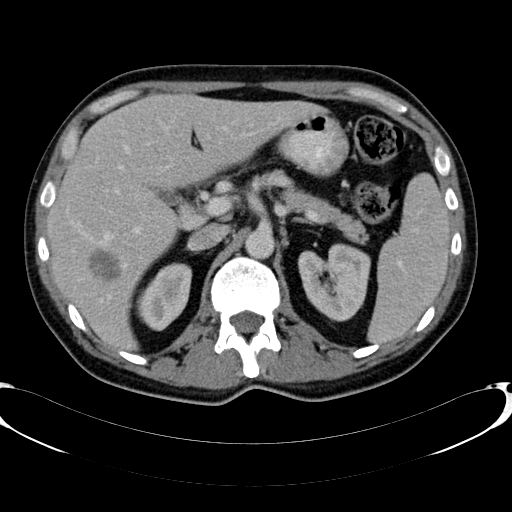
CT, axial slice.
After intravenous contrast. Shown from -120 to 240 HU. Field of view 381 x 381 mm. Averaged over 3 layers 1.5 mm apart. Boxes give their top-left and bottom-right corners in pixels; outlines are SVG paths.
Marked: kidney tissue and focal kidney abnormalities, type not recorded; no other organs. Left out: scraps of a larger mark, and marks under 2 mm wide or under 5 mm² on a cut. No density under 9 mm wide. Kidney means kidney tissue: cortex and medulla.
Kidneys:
Right kidney tissue: outline M171 265H185L191 269V282L188 301L179 316L174 318L167 327L161 330H155L149 327L142 320L140 314V297L144 290L151 283L153 278L159 273V271L162 270L164 267Z, at the level of its upper pole. Left kidney tissue: outline M335 245L353 247L354 249L360 250L362 253L366 254L370 258V273L368 274L366 298L364 299L363 305L357 311L355 316L345 321L332 320L331 318L321 313L309 301L308 297L306 296L304 286L302 285L300 270L298 269V258L304 251H313L324 261L326 262L329 257V250L331 249V247Z.
No focal abnormality is marked in either kidney on this image.